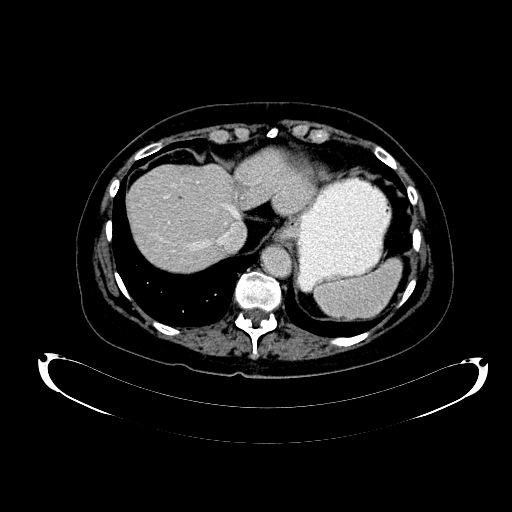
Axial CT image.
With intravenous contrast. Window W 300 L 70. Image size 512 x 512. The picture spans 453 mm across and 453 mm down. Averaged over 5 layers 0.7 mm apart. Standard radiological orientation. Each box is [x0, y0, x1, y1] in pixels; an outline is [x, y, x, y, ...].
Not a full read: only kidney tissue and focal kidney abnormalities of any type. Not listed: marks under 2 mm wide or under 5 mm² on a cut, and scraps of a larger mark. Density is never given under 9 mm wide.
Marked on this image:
The slice lies above the level of the kidneys, by about 5 cm; no kidney tissue is cut.